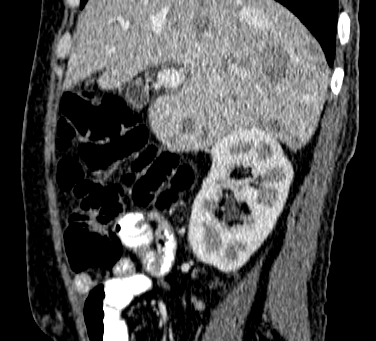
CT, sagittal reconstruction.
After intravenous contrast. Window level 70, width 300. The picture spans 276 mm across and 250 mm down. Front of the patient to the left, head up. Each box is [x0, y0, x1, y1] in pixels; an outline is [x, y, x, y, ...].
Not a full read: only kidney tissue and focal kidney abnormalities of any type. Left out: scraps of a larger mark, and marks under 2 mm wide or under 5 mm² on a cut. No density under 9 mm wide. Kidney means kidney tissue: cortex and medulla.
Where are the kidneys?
Right kidney tissue: [187, 127, 296, 274].
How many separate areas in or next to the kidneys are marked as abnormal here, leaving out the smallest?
None.
No lesion is recorded in the right kidney on this cut.